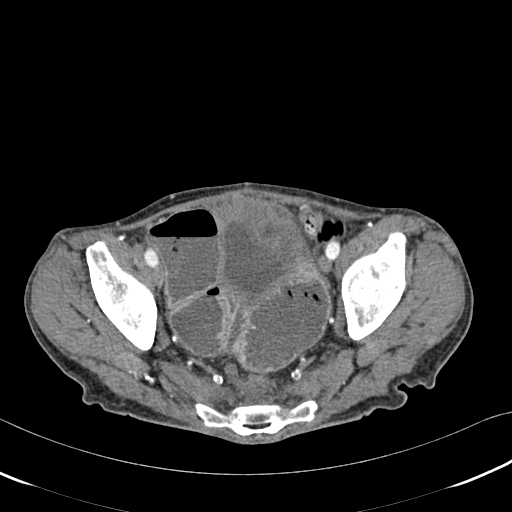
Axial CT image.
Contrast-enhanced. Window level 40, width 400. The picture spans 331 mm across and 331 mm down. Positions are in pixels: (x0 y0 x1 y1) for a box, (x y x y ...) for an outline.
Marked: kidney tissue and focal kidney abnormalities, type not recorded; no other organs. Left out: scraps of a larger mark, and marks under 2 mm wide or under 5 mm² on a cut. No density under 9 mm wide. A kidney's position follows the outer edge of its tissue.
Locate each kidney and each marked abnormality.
This slice is roughly 15 cm below the level of the kidneys and shows no kidney.